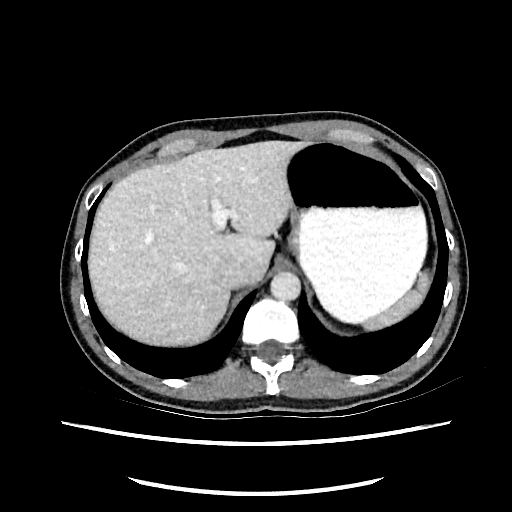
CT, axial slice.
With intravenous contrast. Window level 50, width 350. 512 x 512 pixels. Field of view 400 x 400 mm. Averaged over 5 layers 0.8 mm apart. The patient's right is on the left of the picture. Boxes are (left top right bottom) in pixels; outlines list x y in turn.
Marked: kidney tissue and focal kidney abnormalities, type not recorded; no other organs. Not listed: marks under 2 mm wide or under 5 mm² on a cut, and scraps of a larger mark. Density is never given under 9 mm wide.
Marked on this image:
The slice lies above the level of the kidneys, by roughly 3 cm; no kidney tissue is cut.